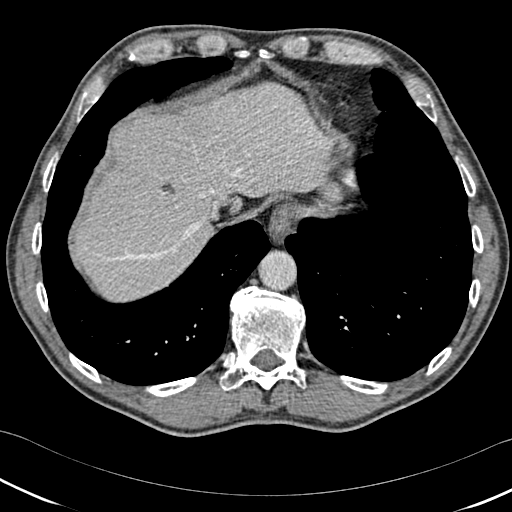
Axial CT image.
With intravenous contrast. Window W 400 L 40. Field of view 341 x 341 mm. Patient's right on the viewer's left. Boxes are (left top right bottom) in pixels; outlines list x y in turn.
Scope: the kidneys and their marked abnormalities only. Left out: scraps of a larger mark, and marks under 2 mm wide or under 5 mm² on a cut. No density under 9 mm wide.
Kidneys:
No kidney is on this slice, which lies about 3 cm above the level of the kidneys.